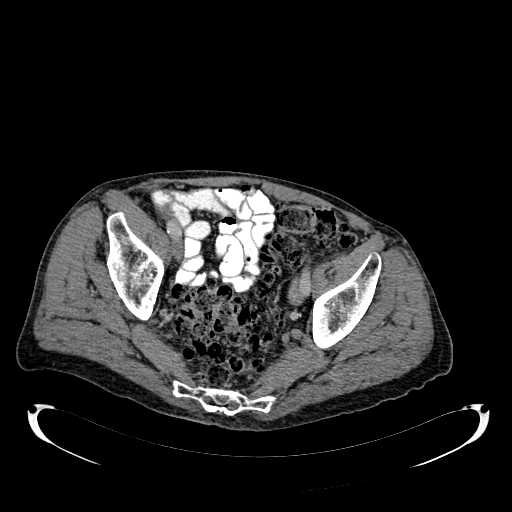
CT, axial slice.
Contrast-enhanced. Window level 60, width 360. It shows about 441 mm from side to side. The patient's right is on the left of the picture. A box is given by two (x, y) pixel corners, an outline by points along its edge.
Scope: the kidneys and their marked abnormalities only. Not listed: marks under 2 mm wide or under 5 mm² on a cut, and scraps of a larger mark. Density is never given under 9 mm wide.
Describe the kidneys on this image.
This slice is about 8 cm below the level of the kidneys and shows no kidney.